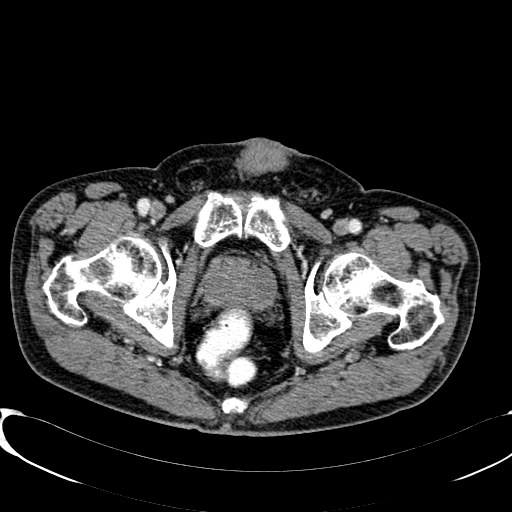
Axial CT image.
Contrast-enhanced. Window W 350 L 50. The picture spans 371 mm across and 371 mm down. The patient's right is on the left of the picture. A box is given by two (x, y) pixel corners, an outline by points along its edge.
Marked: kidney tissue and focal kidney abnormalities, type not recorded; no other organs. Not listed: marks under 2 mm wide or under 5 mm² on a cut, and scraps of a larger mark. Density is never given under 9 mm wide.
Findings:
No kidney is on this slice, which lies about 19 cm below the level of the kidneys.